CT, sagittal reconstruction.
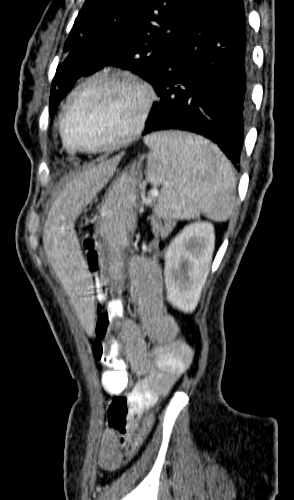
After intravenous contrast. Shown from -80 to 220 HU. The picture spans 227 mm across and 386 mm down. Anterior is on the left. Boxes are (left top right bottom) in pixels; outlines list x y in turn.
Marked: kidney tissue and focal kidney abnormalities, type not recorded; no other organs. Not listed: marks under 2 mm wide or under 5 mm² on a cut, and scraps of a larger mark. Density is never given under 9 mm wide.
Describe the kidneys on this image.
Left kidney tissue: outline (195 222 207 222 209 224 212 224 215 234 212 249 213 252 211 254 211 261 206 279 206 284 193 309 188 310 180 309 177 305 171 303 167 299 169 294 164 284 164 264 165 257 171 248 172 241 187 226).
No focal abnormality is marked in the left kidney on this image.